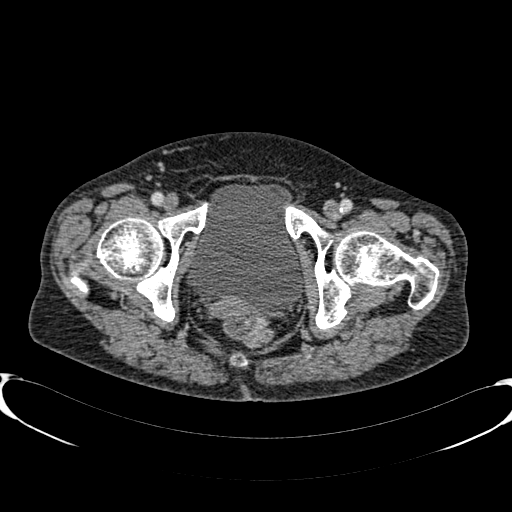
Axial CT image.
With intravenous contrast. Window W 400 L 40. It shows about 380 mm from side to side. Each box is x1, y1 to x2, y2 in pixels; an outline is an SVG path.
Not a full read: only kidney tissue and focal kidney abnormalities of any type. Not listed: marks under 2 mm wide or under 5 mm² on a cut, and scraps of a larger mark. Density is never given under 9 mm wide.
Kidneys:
This slice is roughly 14 cm below the level of the kidney and shows no kidney.